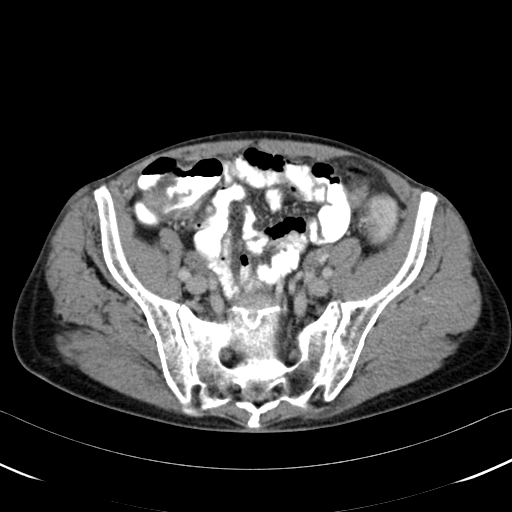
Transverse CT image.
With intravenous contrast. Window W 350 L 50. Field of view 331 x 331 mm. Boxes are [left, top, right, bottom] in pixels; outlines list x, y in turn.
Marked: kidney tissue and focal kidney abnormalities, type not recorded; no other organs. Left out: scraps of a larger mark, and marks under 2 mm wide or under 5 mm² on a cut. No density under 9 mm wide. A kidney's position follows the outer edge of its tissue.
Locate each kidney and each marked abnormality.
The slice lies below the level of the kidneys, by roughly 3 cm; no kidney tissue is cut.